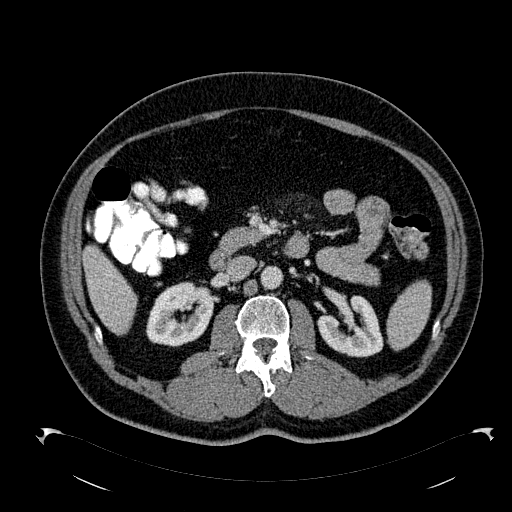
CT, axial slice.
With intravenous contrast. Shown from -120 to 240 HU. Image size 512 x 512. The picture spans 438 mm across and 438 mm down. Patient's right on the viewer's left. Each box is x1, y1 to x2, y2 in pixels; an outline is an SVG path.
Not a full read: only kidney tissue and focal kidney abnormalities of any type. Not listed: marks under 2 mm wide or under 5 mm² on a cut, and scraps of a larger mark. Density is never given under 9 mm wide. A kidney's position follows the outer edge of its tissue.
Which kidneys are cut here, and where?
The right renal parenchyma is at x1=145 y1=281 x2=215 y2=349. The left renal parenchyma is at x1=316 y1=294 x2=384 y2=358; the slice crosses its interpolar region.
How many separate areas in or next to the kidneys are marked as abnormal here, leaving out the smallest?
None.
No focal lesion is recorded in either kidney on this cut.